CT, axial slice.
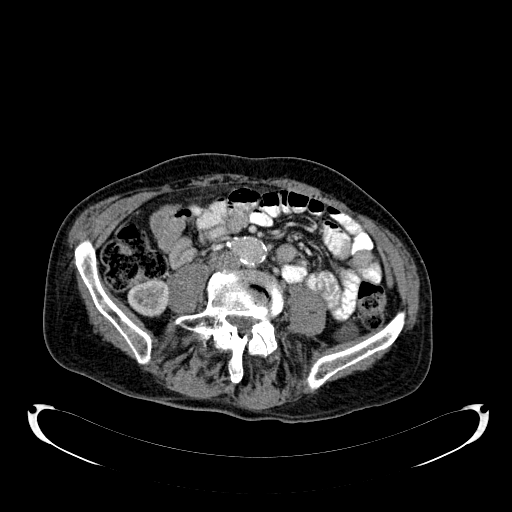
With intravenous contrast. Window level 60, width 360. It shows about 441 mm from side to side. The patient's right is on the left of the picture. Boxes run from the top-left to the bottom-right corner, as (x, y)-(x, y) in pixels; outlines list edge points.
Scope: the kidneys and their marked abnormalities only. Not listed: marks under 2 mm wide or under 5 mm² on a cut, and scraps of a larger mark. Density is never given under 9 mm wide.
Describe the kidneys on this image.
The right renal parenchyma is at (126, 277)-(172, 319); the slice crosses its lower pole. On the left, this cut meets only the abnormality; it joins the kidney tissue on other slices.
Abnormality of the right kidney, lateral part, 6 x 5 mm, at (136, 297)-(144, 305). Abnormality of the left kidney, 24 x 18 mm, outline (349, 320) (352, 320) (357, 325) (359, 329) (359, 337) (349, 343) (340, 344) (332, 337) (332, 334) (335, 331) (338, 330) (342, 324); attenuation near 5 HU, close to water in density.
Summary: two marked abnormalities; the largest, on the left, measures 24 x 18 mm.